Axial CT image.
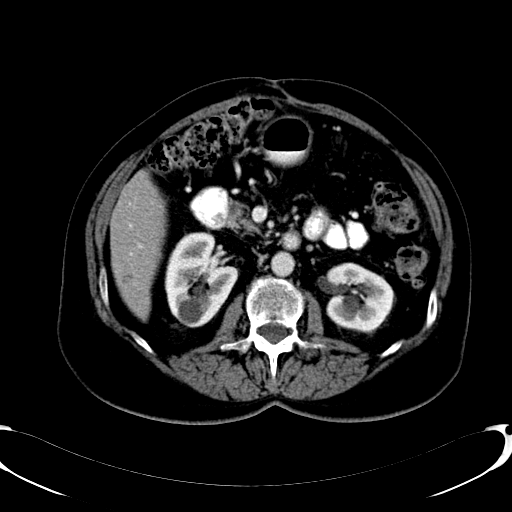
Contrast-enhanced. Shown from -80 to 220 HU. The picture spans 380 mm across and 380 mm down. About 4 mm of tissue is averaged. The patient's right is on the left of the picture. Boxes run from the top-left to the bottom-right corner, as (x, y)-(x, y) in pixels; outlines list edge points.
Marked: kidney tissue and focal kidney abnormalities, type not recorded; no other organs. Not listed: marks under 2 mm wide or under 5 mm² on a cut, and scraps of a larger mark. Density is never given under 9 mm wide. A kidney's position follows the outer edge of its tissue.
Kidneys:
Right kidney tissue: (164, 231)-(240, 329). Left kidney tissue: outline (344, 263) (357, 264) (363, 268) (368, 269) (369, 271) (375, 272) (391, 286) (394, 293) (391, 313) (388, 315) (385, 321) (371, 333) (366, 333) (365, 331) (348, 329) (347, 327) (337, 325) (327, 314) (327, 303) (335, 295) (344, 296) (343, 309) (348, 314) (356, 314) (360, 307) (364, 304) (366, 298) (366, 292) (363, 287) (360, 285) (353, 284) (334, 285) (331, 284) (327, 279) (327, 272) (330, 269).
The right kidney has a lesion of 20 x 18 mm, posterior part, at (177, 297)-(204, 325); about 15 HU inside, close to water in density.
Lesion of the left kidney, 15 x 14 mm, at (342, 295)-(360, 315); mean about 15 HU, near water density.